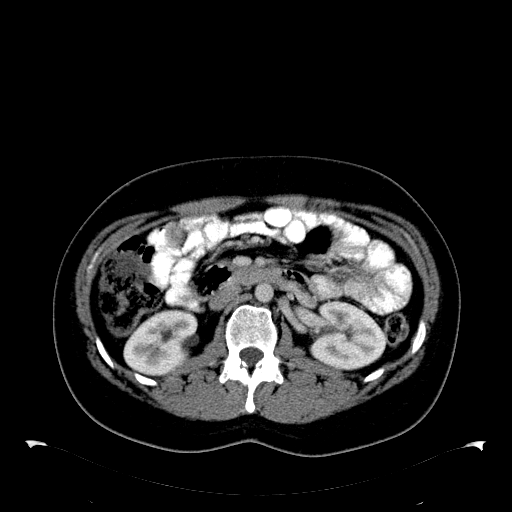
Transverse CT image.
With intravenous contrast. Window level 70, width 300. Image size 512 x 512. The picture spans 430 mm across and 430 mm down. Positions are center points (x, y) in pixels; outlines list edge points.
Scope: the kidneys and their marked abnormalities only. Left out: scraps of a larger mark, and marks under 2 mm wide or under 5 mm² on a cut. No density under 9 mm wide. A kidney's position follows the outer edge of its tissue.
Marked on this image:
Right kidney tissue: outline (163, 311) (179, 311) (191, 314) (196, 320) (196, 330) (194, 335) (187, 339) (185, 343) (182, 345) (182, 347) (188, 351) (187, 360) (180, 367) (170, 371) (166, 375) (152, 376) (142, 373) (141, 371) (130, 366) (123, 356) (123, 350) (127, 341) (139, 326) (146, 320) (153, 317) (155, 314). Left kidney tissue: outline (333, 301) (345, 302) (346, 304) (360, 308) (362, 311) (367, 313) (371, 318) (374, 319) (375, 322) (379, 325) (383, 334) (387, 338) (386, 348) (383, 351) (382, 355) (369, 366) (352, 370) (343, 370) (327, 366) (326, 364) (319, 362) (312, 356) (311, 345) (319, 337) (324, 335) (334, 335) (335, 333) (344, 333) (349, 338) (351, 335) (351, 332) (349, 330) (344, 330) (342, 326) (332, 325) (328, 319) (325, 319) (320, 316) (320, 307) (326, 304) (327, 302); the slice crosses its mid portion.
No focal abnormality is marked in either kidney on this image.